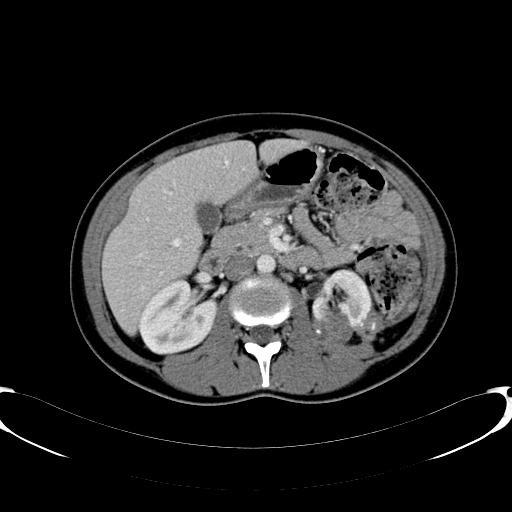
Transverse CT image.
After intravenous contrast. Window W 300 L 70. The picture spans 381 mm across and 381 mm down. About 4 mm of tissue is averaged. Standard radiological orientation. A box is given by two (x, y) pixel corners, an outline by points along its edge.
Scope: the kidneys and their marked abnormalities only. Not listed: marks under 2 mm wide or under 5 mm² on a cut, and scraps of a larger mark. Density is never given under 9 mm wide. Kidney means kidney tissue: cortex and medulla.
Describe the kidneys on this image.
Right kidney (139, 279)-(218, 356); the slice crosses its middle third. Left kidney tissue: outline (342, 270) (352, 272) (359, 276) (367, 289) (369, 297) (371, 298) (371, 306) (368, 312) (354, 327) (351, 326) (352, 325) (348, 321) (347, 317) (345, 317) (342, 314) (338, 314) (333, 310) (332, 311) (333, 312) (323, 316) (321, 319) (314, 319) (314, 302) (320, 296) (327, 297) (329, 304) (332, 307) (337, 306) (343, 299) (345, 294) (343, 288) (337, 284) (335, 284) (332, 289) (332, 292) (329, 293) (325, 287) (327, 281) (336, 272).
| Finding | Site and notes | Size | Density | Location |
|---|---|---|---|---|
| lesion, left kidney | posterior part | 52 x 25 mm | mean about 65 HU, darker than the nearby kidney tissue (about 140 HU) | outline (370, 309) (374, 309) (381, 317) (382, 326) (379, 329) (375, 340) (369, 343) (365, 343) (362, 340) (357, 331) (353, 331) (351, 338) (349, 340) (340, 345) (332, 344) (317, 336) (312, 326) (313, 319) (324, 319) (324, 318) (321, 318) (328, 313) (337, 312) (348, 317) (348, 320) (353, 327) (361, 326) (364, 317) |
The right kidney shows no marked lesion here.